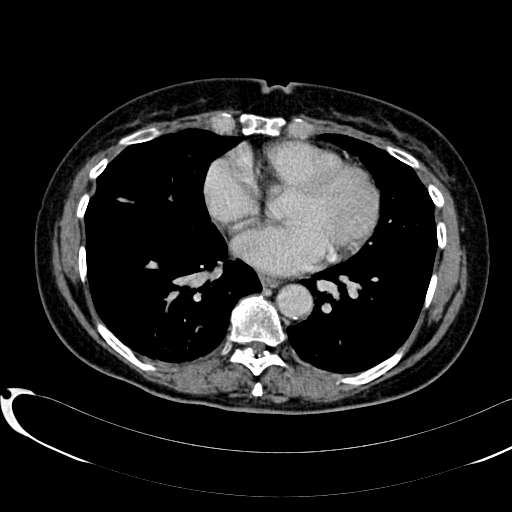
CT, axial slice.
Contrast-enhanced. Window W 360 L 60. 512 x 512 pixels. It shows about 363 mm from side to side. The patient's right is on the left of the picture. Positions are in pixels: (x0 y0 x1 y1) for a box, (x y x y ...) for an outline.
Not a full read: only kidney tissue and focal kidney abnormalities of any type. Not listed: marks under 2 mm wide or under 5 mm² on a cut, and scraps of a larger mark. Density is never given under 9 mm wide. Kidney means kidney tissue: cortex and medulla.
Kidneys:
The slice lies above the level of the kidneys, by roughly 10 cm; no kidney tissue is cut.